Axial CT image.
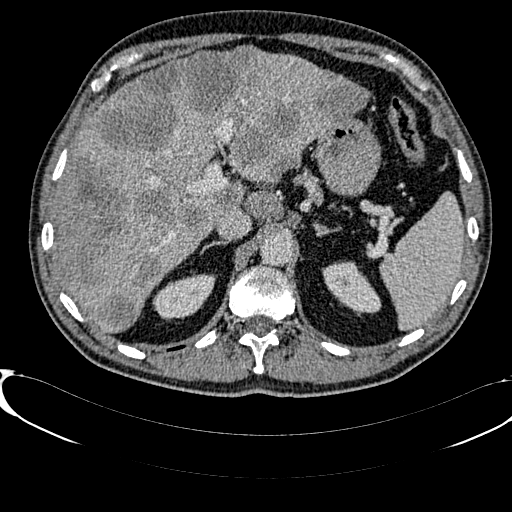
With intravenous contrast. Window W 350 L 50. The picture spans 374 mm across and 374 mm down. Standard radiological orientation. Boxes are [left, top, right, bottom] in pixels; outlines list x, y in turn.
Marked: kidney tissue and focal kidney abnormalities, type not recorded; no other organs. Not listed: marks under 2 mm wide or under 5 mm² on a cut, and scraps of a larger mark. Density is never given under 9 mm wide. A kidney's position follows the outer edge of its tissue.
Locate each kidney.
Right kidney [154, 273, 216, 321], at the level of its upper pole. Left kidney tissue: [321, 261, 381, 315], at the level of its upper pole.
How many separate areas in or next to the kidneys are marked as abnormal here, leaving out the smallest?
None.
No focal abnormality is recorded in either kidney on this cut.